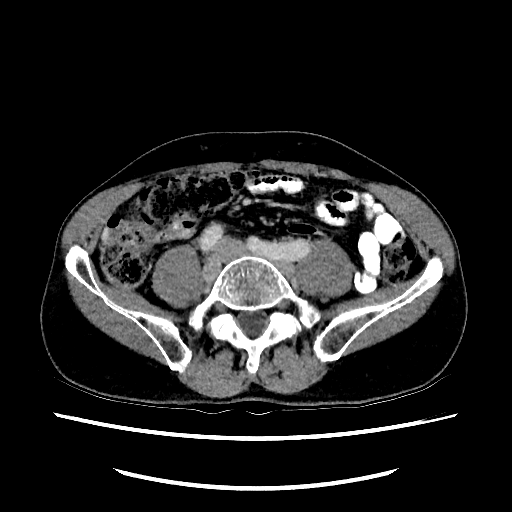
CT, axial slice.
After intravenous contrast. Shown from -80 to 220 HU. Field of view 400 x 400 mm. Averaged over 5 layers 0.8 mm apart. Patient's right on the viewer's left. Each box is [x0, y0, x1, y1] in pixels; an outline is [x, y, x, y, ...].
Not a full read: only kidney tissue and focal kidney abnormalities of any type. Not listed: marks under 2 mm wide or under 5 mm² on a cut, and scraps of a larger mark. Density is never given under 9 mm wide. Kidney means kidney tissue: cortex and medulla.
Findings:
This slice is roughly 6 cm below the level of the kidneys and shows no kidney.